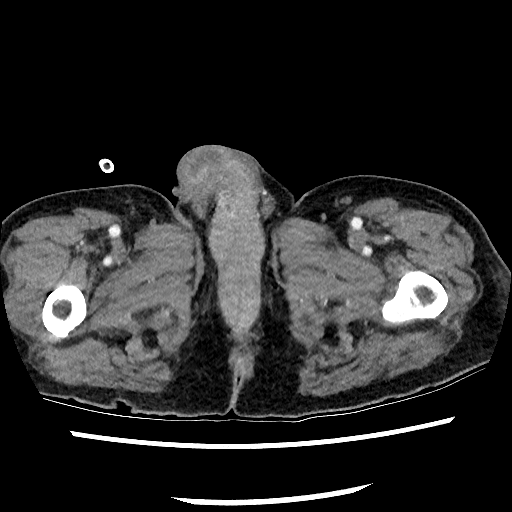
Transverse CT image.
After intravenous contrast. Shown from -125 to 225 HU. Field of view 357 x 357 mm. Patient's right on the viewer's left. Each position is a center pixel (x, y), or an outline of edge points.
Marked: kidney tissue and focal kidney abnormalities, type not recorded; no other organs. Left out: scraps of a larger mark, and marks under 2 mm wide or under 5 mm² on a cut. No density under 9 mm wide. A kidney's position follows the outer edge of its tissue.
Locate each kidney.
The slice lies below the level of the kidneys, by about 18 cm; no kidney tissue is cut.
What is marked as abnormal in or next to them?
None.